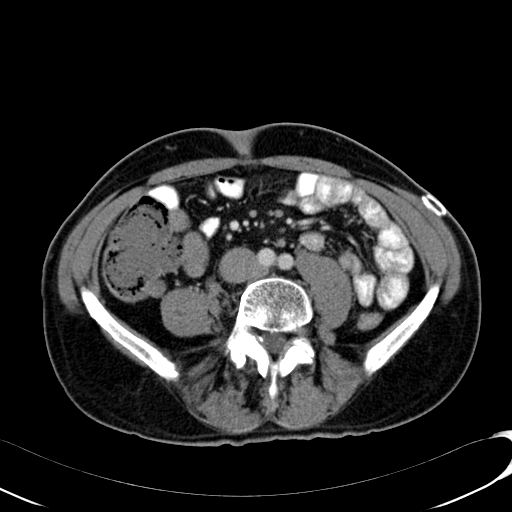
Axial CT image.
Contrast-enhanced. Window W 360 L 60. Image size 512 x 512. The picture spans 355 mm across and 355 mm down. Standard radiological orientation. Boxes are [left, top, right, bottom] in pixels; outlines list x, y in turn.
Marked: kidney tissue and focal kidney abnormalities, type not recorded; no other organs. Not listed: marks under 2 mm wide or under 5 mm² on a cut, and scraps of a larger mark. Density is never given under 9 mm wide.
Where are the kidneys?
No kidney is on this slice, which lies less than 3 cm below the level of the kidneys.
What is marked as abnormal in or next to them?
None.